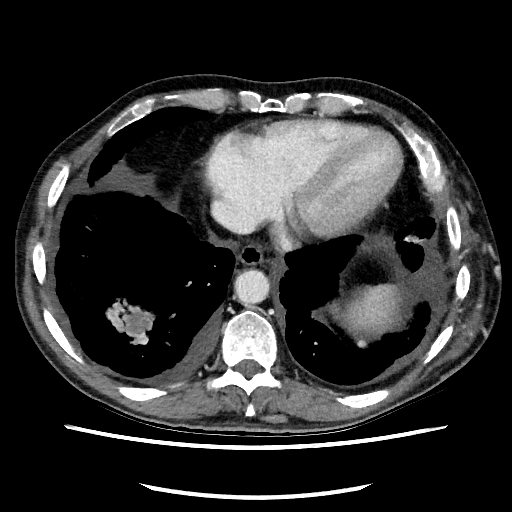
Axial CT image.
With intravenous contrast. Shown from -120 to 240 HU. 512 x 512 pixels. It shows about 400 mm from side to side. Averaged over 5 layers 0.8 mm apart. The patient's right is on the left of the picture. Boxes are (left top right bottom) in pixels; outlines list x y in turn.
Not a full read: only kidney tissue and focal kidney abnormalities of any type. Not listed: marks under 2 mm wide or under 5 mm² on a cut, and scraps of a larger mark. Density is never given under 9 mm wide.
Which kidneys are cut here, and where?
The slice lies above the level of the kidneys, by roughly 5 cm; no kidney tissue is cut.
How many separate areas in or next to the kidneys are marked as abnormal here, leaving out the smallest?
None.